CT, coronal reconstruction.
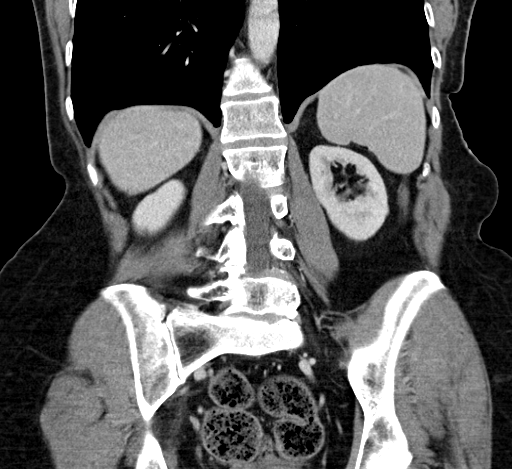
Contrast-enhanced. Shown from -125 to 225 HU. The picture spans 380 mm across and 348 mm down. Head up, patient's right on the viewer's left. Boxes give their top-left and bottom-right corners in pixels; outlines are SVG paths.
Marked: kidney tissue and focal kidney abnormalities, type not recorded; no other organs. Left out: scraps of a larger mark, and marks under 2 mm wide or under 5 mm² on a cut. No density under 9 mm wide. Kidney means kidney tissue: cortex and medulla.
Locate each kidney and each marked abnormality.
The right renal parenchyma is at x1=130 y1=178 x2=187 y2=236. The left renal parenchyma is at x1=308 y1=143 x2=390 y2=243.
No abnormality is recorded in either kidney on this cut.